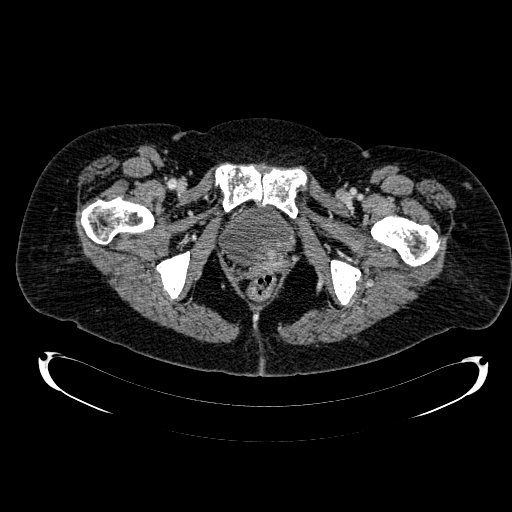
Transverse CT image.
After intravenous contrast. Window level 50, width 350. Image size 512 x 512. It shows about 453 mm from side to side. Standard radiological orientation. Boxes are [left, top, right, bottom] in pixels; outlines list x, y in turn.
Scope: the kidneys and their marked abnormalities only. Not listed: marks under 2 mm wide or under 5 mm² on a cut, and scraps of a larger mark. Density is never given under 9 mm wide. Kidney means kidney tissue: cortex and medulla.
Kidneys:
The slice lies below the level of the kidneys, by roughly 18 cm; no kidney tissue is cut.